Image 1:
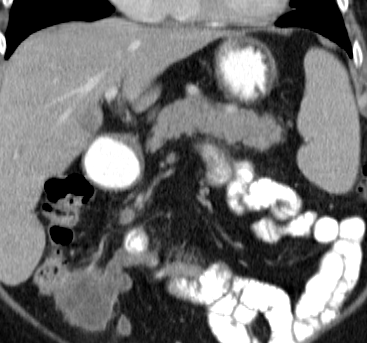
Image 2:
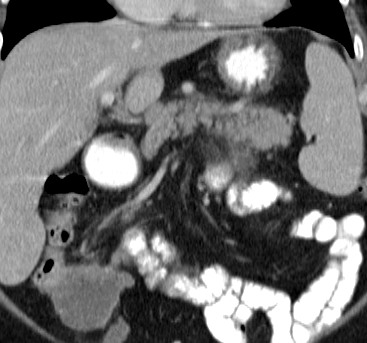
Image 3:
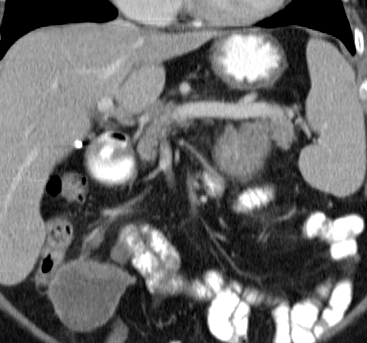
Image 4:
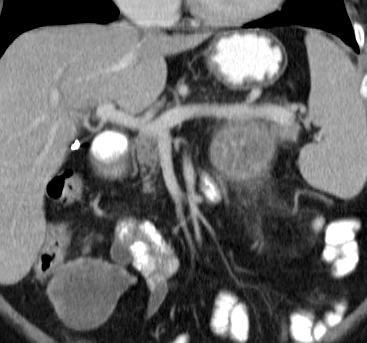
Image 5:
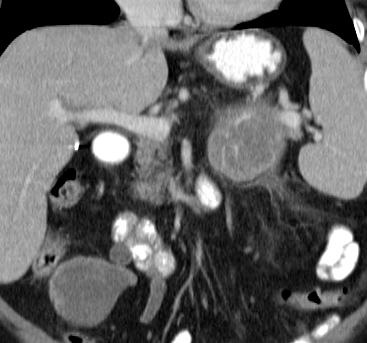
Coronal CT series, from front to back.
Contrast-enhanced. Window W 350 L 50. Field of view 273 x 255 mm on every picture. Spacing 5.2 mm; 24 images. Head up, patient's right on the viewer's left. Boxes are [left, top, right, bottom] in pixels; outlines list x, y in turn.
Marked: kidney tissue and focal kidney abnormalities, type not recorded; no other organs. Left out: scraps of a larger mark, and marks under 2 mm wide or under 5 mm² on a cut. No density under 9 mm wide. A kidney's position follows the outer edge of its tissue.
On the left, a mass goes on past image 5.
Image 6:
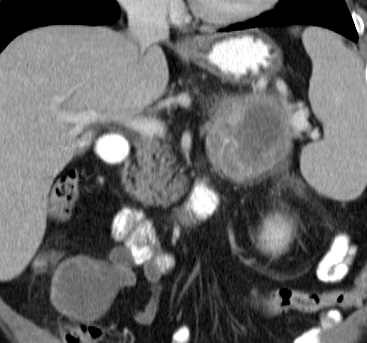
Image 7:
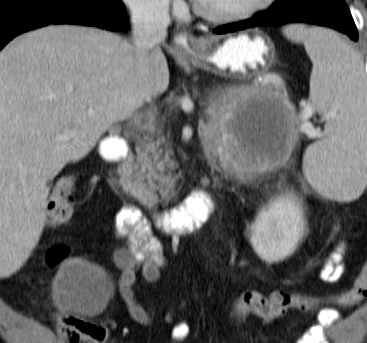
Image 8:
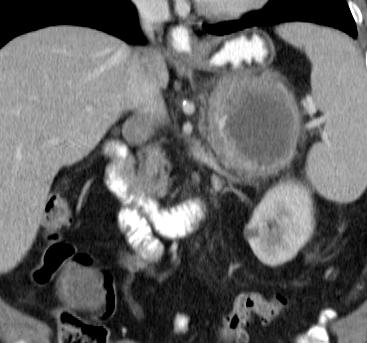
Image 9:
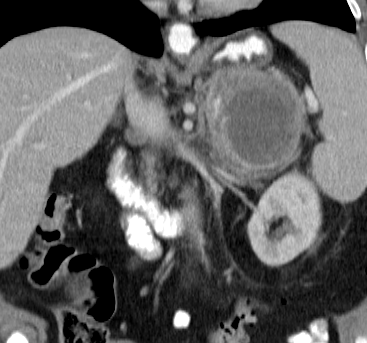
Left kidney: first seen on image 6. Image 8: left kidney outline [285, 183, 296, 183, 306, 188, 309, 192, 313, 202, 313, 231, 310, 239, 305, 246, 298, 252, 292, 260, 279, 267, 271, 268, 263, 264, 258, 259, 252, 251, 250, 243, 248, 240, 259, 234, 258, 229, 256, 227, 248, 229, 247, 226, 250, 222, 255, 209, 259, 205, 264, 196, 275, 187]. 12 x 9 mm abnormality of the left kidney, seen from image 7 to 8; on image 8 it is at [242, 225, 260, 240]; mean about 30 HU, darker than the nearby kidney tissue (about 105 HU). A mass on the left continues beyond image 9.
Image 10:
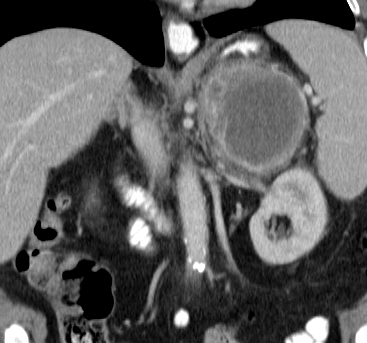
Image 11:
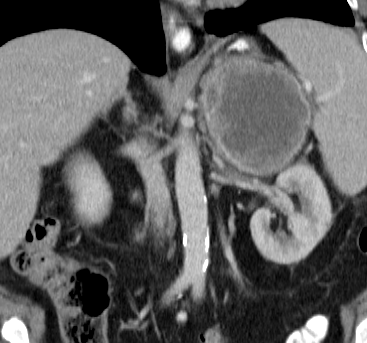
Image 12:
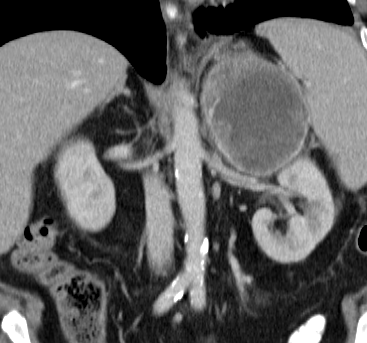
The right kidney comes into view on image 11. Image 10: left kidney outline [291, 169, 298, 169, 307, 172, 317, 181, 325, 197, 328, 221, 322, 236, 310, 252, 305, 256, 291, 264, 271, 265, 264, 262, 255, 250, 250, 235, 250, 220, 255, 212, 258, 210, 264, 197, 271, 191, 275, 179, 283, 172]. On the left, a mass goes on past image 12.
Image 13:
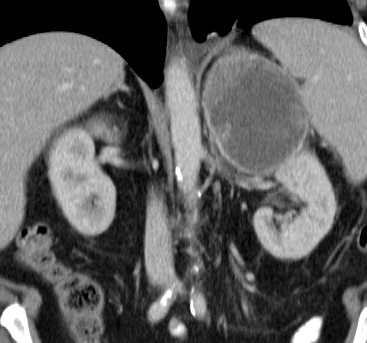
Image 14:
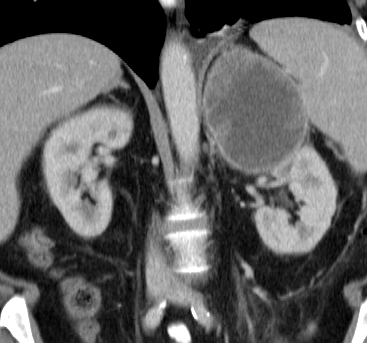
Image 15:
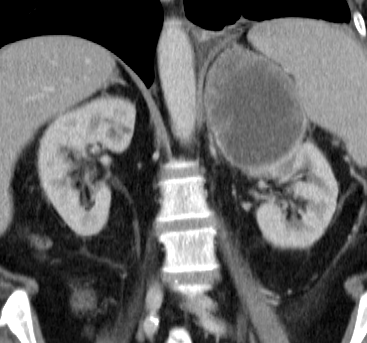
Image 13: right kidney [47, 119, 119, 239] and left kidney outline [304, 154, 313, 156, 321, 164, 326, 172, 332, 185, 335, 196, 336, 214, 334, 217, 334, 222, 331, 230, 308, 256, 299, 260, 278, 259, 268, 252, 260, 243, 255, 232, 253, 219, 255, 212, 258, 208, 270, 208, 275, 214, 274, 222, 278, 229, 283, 221, 289, 222, 301, 213, 302, 209, 305, 206, 305, 204, 294, 193, 293, 190, 291, 191, 288, 188, 284, 187, 275, 178, 275, 173, 280, 169, 281, 166, 285, 165, 287, 161, 293, 161, 298, 156]. The right kidney has an abnormality of 7 x 6 mm, anteromedial part, at the junction of the mid portion and upper pole, seen on image 14, [108, 129, 119, 138]. Right renal abnormality, medial part, at the junction of the mid portion and upper pole, seen on image 15, [123, 128, 133, 134]. A mass on the left continues beyond image 15.
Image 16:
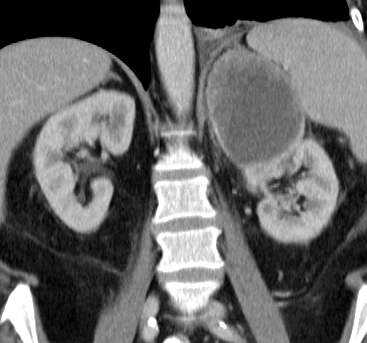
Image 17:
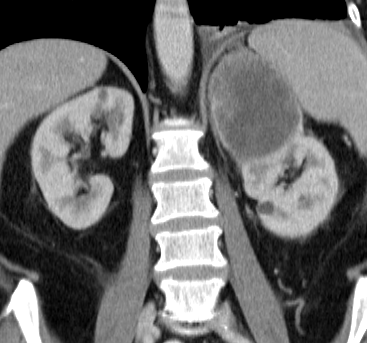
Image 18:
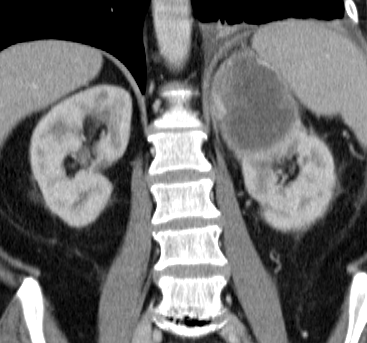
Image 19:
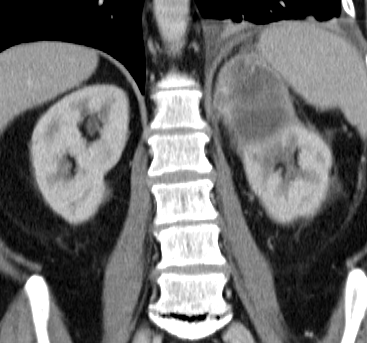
Image 17: right kidney [29, 84, 136, 232] and left kidney outline [294, 135, 313, 138, 320, 142, 326, 148, 332, 157, 336, 169, 338, 191, 336, 203, 328, 218, 310, 235, 306, 237, 284, 238, 272, 233, 261, 222, 260, 214, 261, 213, 270, 215, 274, 208, 273, 205, 270, 202, 265, 202, 259, 205, 256, 200, 247, 194, 244, 188, 244, 180, 242, 177, 241, 168, 244, 163, 250, 160, 265, 157, 276, 151]. The right kidney has an abnormality of 8 x 8 mm, upper pole, on images 17 to 18, widest on image 17 at [98, 88, 110, 100]. Abnormality of the left kidney, 13 x 11 mm, on images 16 to 18, widest on image 17 at [256, 200, 275, 217]; about 10 HU inside, near water density, lower than the kidney tissue beside it (about 120 HU). A mass on the left continues beyond image 19.
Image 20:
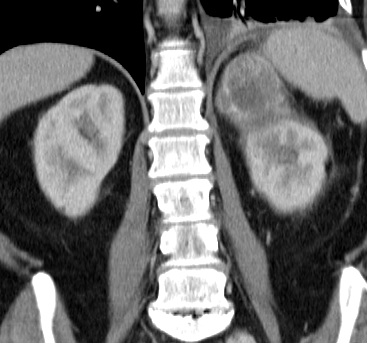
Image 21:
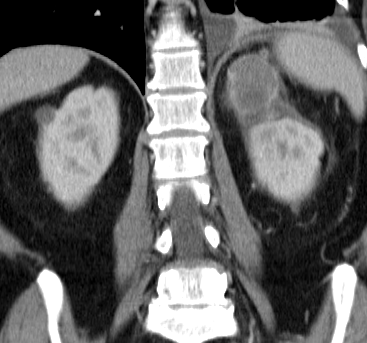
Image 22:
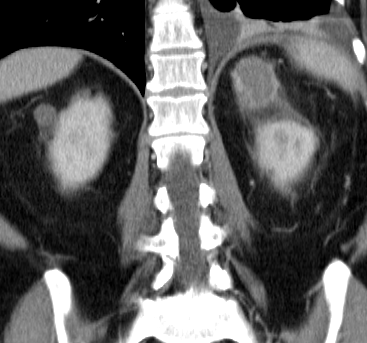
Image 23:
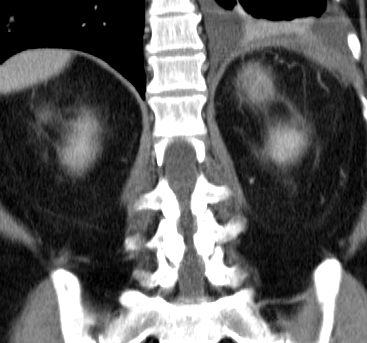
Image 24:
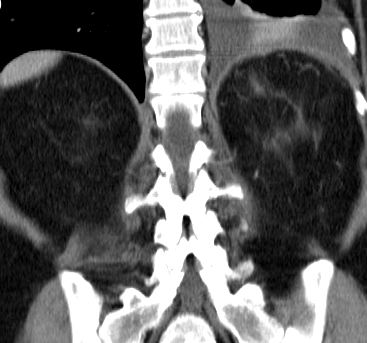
On image 23, right kidney [62, 115, 99, 170] and left kidney [265, 123, 308, 165]. Right renal abnormality, on image 20 at [61, 207, 66, 212]; smaller than 5 mm in this plane. Mass next to the left kidney, 99 x 72 mm, on images 2 to 23, widest on image 13 at outline [240, 48, 256, 53, 285, 69, 296, 83, 304, 103, 304, 138, 289, 155, 285, 164, 274, 171, 270, 175, 271, 177, 255, 177, 250, 173, 238, 171, 238, 169, 221, 154, 213, 139, 203, 109, 205, 84, 212, 69, 220, 59, 227, 53, 225, 51]; more likely adrenal than renal; about 30 HU inside, lower than the kidney tissue beside it (about 110 HU). Abnormality of the right kidney, posterolateral upper pole, 18 x 16 mm, seen from image 20 to 23; on image 22 it is at [33, 104, 58, 126]; about 30 HU inside, lower than the kidney tissue beside it (about 95 HU). The left kidney ends on image 23. Right kidney: last seen on image 23.
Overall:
Right kidney: about 12 cm long, about 230 mL of kidney tissue, five marked abnormalities.
Left kidney: about 230 mL of kidney tissue, two marked abnormalities, not counting the mass next to it (more likely adrenal than renal).